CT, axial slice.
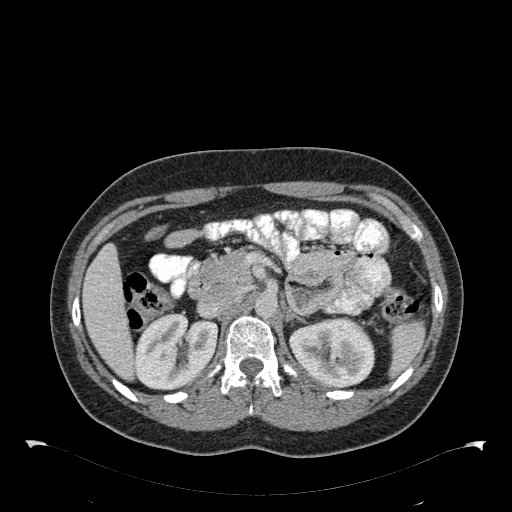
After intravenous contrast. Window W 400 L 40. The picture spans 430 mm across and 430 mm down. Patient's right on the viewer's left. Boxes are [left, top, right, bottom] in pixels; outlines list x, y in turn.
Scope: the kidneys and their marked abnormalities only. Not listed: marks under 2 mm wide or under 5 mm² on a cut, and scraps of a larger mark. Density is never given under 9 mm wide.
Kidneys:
Right kidney tissue: [134, 312, 220, 392]. The left renal parenchyma is at [287, 317, 376, 389], at the level of its upper pole.
No focal abnormality is marked in either kidney on this image.